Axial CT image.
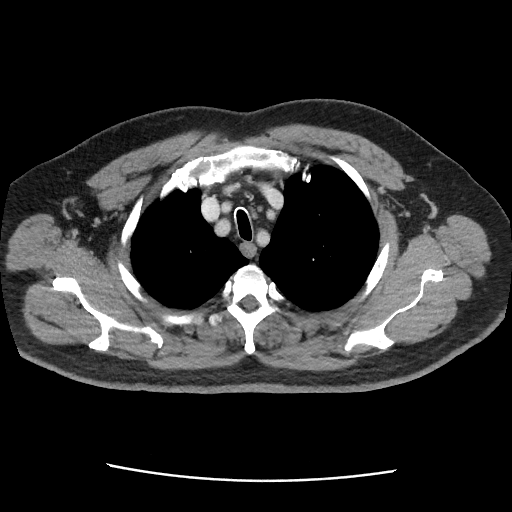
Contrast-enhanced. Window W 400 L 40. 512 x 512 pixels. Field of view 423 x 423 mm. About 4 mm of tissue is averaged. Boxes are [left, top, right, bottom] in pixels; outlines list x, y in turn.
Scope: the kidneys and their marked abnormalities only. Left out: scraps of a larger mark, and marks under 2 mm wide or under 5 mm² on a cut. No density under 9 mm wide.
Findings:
No kidney is on this slice, which lies roughly 24 cm above the level of the kidneys.